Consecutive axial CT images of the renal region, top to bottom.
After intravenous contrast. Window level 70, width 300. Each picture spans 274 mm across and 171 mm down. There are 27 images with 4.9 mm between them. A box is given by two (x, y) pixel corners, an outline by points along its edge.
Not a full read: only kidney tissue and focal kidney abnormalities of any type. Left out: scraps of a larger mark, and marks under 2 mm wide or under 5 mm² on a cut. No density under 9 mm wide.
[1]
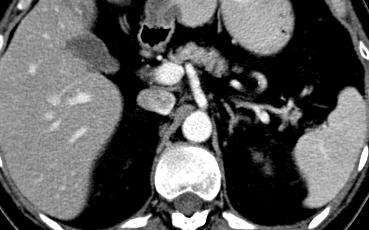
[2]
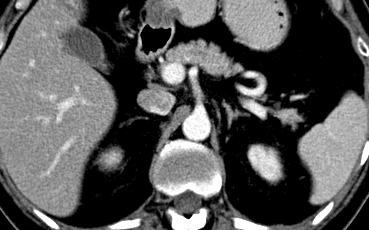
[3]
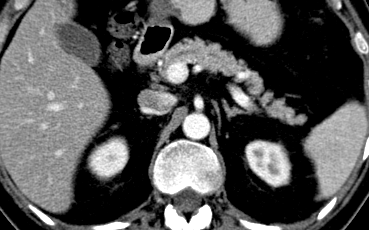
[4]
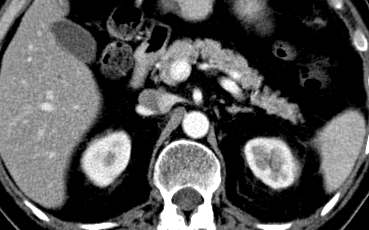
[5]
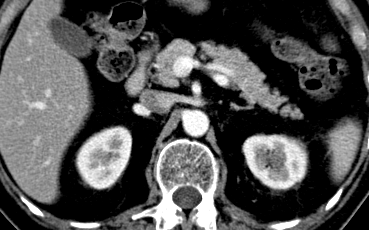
The left kidney comes into view on image 2. The right kidney comes into view on image 2. On image 5, right kidney (76, 126)-(134, 191) and left kidney (241, 133)-(309, 192). Images 1 to 5: no focal abnormality recorded.
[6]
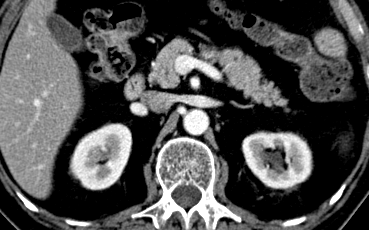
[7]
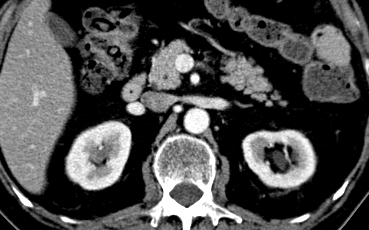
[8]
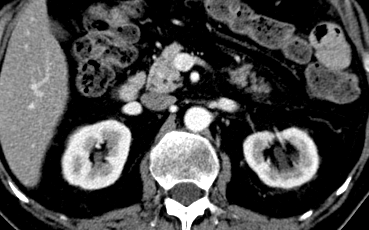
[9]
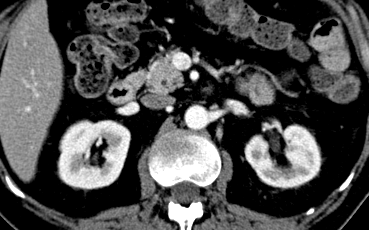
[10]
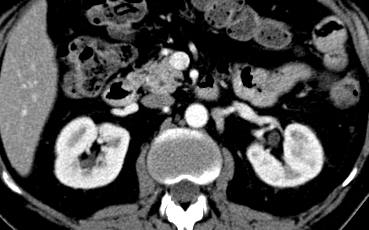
Image 6: right kidney (69, 122)-(134, 192) and left kidney (240, 130)-(314, 191). No focal abnormality is marked on images 6 to 10.
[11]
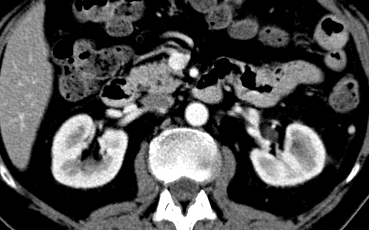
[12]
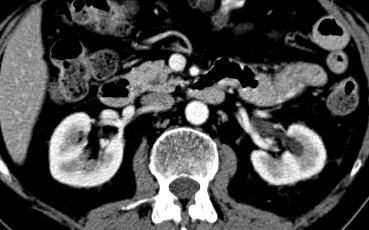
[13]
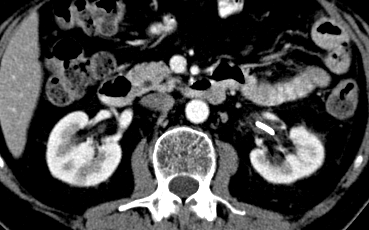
On image 12, right kidney (47, 111)-(125, 189) and left kidney (249, 122)-(328, 187). No focal abnormality is marked on images 11 to 13.
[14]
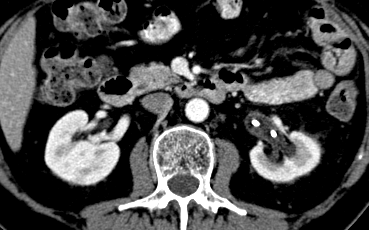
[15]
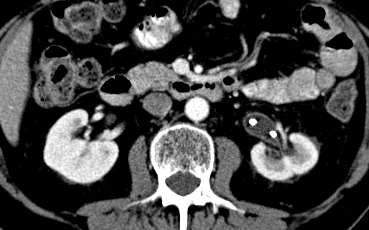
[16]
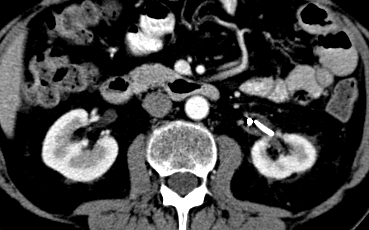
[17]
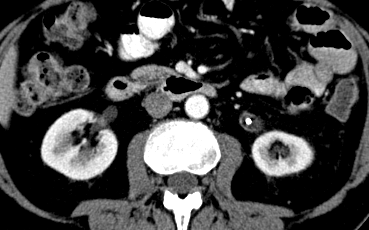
Image 16: right kidney (40, 107)-(120, 184) and left kidney (249, 131)-(319, 181). Images 14 to 17: no focal abnormality recorded.
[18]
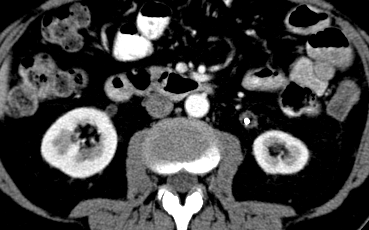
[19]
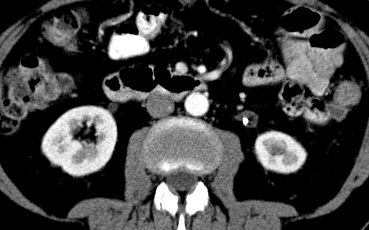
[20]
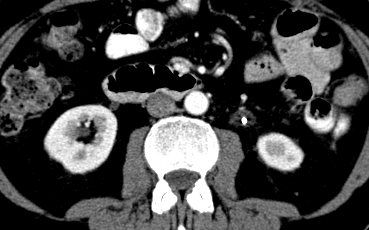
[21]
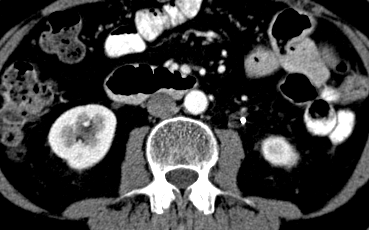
Image 21: right kidney (47, 102)-(119, 172) and left kidney (260, 134)-(301, 168). No focal abnormality is marked on images 18 to 21.
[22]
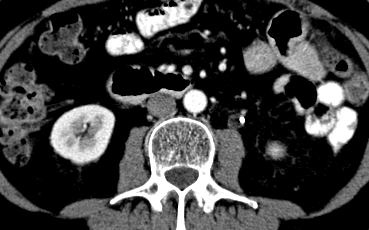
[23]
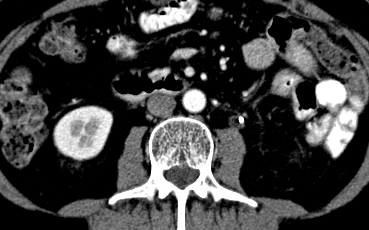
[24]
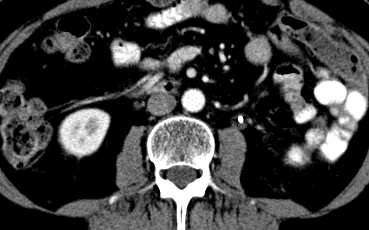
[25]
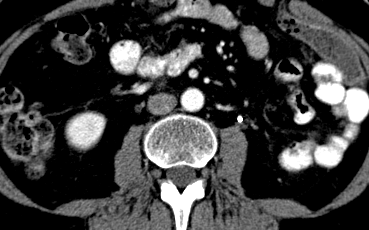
On image 23, right kidney (53, 104)-(115, 162). No focal abnormality is marked on images 22 to 25. Left kidney: last seen on image 22.
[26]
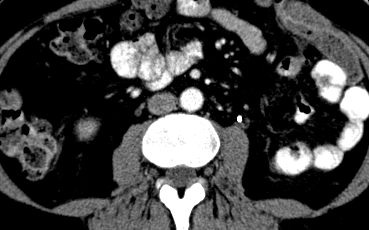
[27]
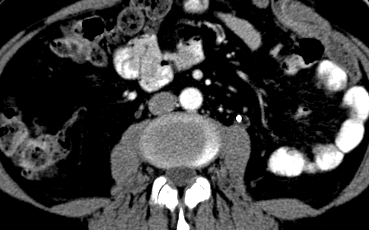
On image 26, right kidney (76, 119)-(98, 141). Images 26 to 27: no focal abnormality recorded. Right kidney: last seen on image 26.
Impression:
The right kidney measures about 12.5 cm from pole to pole (tissue volume about 180 mL), with no marked focal abnormalities.
The left kidney measures about 10.5 cm from pole to pole (tissue volume about 120 mL), with no marked focal abnormalities.